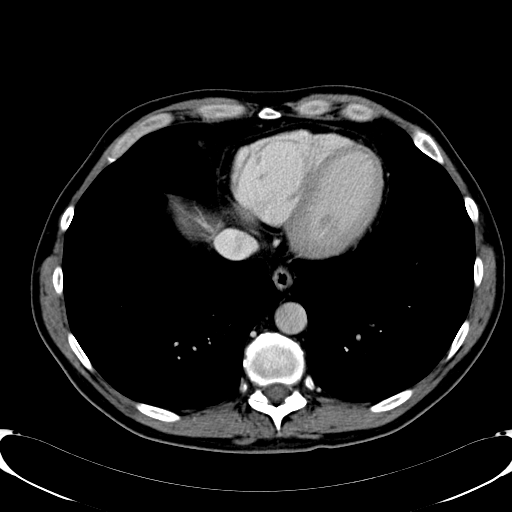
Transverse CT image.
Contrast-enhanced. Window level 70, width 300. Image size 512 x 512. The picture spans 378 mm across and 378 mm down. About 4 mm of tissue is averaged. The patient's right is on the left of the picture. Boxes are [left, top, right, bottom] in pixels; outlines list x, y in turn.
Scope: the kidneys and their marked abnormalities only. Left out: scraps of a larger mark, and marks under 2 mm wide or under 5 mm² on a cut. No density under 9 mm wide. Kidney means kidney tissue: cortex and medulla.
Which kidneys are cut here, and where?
This slice is about 7 cm above the level of the kidney and shows no kidney.
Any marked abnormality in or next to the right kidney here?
No.
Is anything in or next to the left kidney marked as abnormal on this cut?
No.